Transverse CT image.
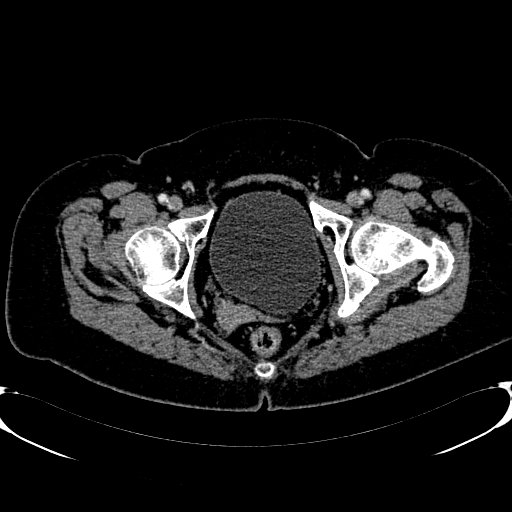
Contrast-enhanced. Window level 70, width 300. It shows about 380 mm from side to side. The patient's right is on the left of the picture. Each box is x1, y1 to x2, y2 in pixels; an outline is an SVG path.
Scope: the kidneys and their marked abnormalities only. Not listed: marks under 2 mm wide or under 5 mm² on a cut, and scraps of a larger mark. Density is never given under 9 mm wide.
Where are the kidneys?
No kidney is on this slice, which lies roughly 15 cm below the level of the kidney.
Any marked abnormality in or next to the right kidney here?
No.
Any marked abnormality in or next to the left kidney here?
No.